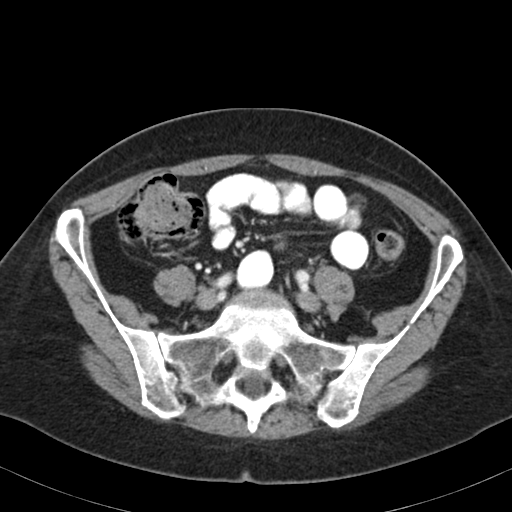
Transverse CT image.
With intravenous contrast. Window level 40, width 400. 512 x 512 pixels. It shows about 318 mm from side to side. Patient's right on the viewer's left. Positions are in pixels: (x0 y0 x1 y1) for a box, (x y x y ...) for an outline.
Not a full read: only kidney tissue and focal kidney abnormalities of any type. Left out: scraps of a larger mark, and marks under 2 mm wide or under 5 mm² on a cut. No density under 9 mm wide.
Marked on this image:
No kidney is on this slice, which lies about 9 cm below the level of the kidneys.